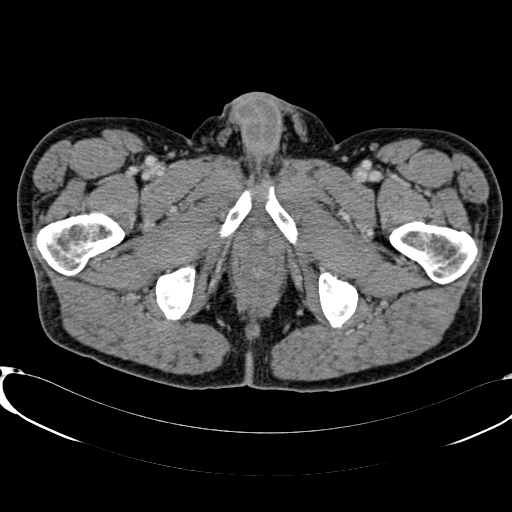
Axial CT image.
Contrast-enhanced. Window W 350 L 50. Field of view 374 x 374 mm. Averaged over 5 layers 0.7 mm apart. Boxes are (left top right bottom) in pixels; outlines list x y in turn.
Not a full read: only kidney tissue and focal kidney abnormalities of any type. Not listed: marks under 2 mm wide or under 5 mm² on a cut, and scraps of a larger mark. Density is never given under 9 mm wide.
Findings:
No kidney is on this slice, which lies roughly 23 cm below the level of the kidneys.